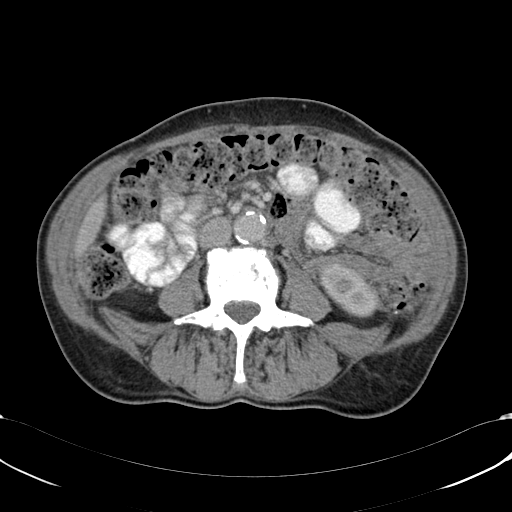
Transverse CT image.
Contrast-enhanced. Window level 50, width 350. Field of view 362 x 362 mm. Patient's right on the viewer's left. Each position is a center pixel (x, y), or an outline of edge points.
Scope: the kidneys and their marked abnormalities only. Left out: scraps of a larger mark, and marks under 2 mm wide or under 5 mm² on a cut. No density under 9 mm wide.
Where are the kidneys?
This cut lies at the very end of the right kidney. Left kidney tissue: outline (340, 264) (356, 271) (376, 292) (377, 307) (370, 316) (366, 318) (358, 318) (354, 316) (337, 303) (326, 292) (322, 283) (322, 273) (327, 268), cut through its lower third.
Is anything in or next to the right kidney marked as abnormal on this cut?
No.
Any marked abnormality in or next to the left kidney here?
No. No focal abnormality is marked in the left kidney on this image.